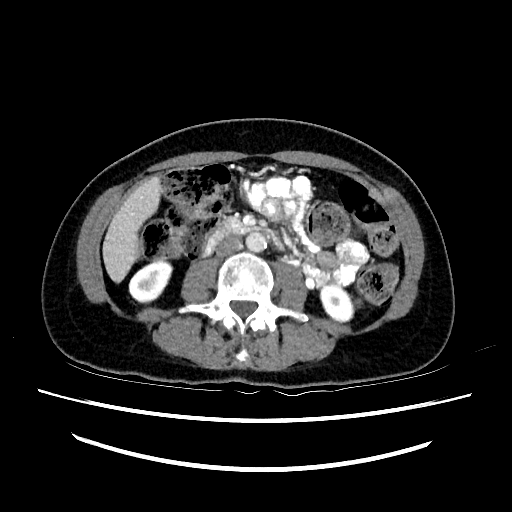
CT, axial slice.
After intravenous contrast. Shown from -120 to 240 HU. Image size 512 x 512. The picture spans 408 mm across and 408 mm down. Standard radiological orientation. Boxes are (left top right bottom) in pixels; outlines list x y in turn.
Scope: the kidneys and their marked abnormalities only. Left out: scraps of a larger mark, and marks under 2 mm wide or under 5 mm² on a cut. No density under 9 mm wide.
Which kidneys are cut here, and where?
Right kidney tissue: outline (157 262 167 262 172 266 172 274 165 288 158 296 152 300 147 302 136 301 130 295 129 292 129 284 131 279 143 268), at the level of its lower third. Left kidney tissue: outline (327 286 338 286 349 294 350 300 353 306 354 315 348 321 336 320 332 318 325 311 321 300 321 291 324 287), cut through its lower third.
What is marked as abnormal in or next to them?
No lesion is recorded in either kidney on this cut.